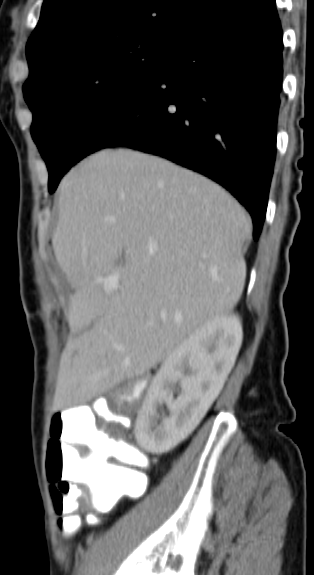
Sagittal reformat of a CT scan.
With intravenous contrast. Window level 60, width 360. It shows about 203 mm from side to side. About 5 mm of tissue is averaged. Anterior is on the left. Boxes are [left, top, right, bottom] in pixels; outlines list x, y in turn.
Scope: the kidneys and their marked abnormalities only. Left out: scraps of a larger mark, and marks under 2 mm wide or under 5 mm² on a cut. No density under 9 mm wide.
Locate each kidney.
The right renal parenchyma is at [131, 313, 244, 457].
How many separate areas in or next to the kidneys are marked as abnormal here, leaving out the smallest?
None to list on this cut.